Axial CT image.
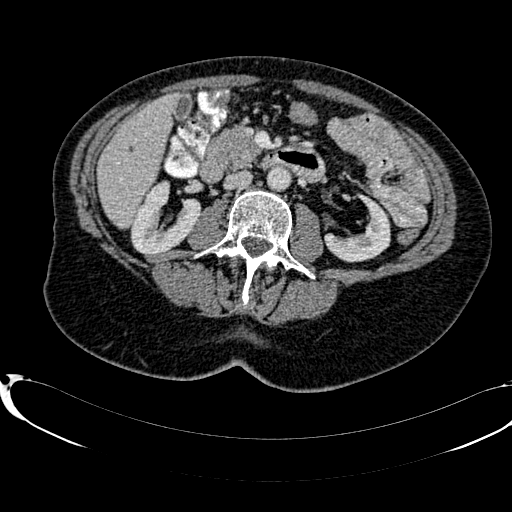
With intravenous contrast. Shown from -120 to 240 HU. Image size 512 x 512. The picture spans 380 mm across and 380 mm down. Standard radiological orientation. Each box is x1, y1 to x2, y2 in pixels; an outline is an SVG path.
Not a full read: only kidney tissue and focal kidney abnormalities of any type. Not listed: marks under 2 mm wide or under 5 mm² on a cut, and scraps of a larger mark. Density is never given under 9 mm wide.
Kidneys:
The right renal parenchyma is at x1=130 y1=180 x2=203 y2=257. The left renal parenchyma is at x1=323 y1=193 x2=393 y2=265, cut through its interpolar region.
No focal abnormality is marked in either kidney on this image.